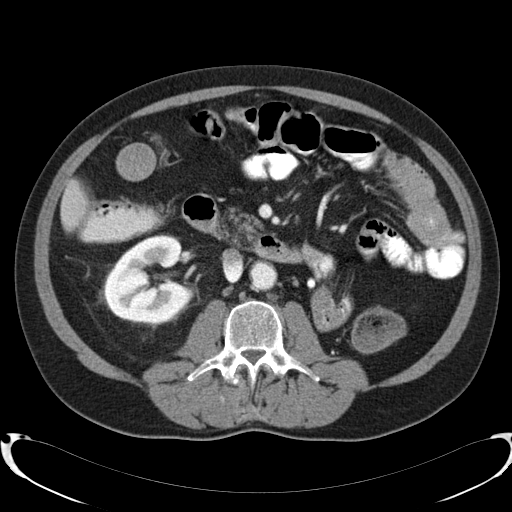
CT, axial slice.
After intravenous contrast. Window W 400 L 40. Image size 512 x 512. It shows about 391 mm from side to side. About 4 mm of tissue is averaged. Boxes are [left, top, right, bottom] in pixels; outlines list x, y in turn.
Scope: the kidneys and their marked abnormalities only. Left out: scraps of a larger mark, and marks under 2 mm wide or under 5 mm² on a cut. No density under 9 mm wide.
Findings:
Right kidney tissue: outline [153, 237, 174, 238, 181, 245, 181, 254, 179, 255, 178, 261, 173, 265, 162, 266, 159, 263, 156, 263, 155, 265, 148, 266, 144, 269, 144, 271, 147, 274, 148, 278, 147, 288, 157, 289, 158, 291, 162, 284, 168, 283, 182, 285, 183, 287, 194, 288, 194, 296, 192, 297, 189, 304, 173, 320, 164, 323, 159, 323, 158, 325, 153, 325, 152, 323, 124, 320, 123, 318, 117, 316, 110, 309, 105, 297, 105, 285, 107, 278, 109, 277, 111, 271, 114, 269, 115, 265, 120, 260, 120, 258, 132, 247, 138, 245, 140, 242, 147, 240, 148, 238], at the level of its mid portion. The left renal fossa holds no kidney.
No lesion is recorded in the right kidney on this cut.